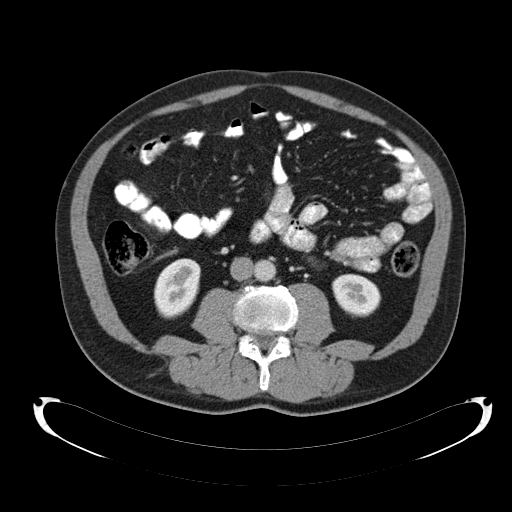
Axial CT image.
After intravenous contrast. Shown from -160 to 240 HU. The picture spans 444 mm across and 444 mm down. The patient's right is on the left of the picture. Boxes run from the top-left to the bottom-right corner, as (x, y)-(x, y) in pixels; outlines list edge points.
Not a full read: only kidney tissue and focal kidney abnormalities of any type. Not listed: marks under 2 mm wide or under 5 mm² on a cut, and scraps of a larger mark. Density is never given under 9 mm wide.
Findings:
Right kidney (152, 256)-(202, 320), cut through its lower third. Left kidney (330, 272)-(383, 318), cut through its lower third.
No abnormality is recorded in either kidney on this cut.